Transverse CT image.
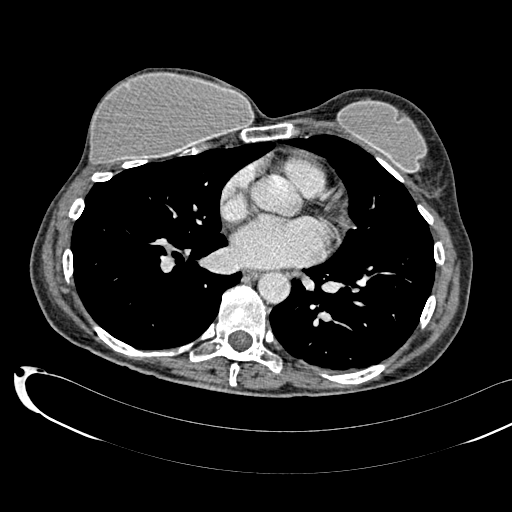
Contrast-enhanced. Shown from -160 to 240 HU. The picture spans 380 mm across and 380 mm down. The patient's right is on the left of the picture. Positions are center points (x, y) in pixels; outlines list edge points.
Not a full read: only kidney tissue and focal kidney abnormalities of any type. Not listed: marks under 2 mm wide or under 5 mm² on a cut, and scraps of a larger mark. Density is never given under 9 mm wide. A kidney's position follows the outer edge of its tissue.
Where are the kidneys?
This slice is about 9 cm above the level of the kidneys and shows no kidney.
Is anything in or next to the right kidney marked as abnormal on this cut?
No.
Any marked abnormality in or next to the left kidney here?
No.